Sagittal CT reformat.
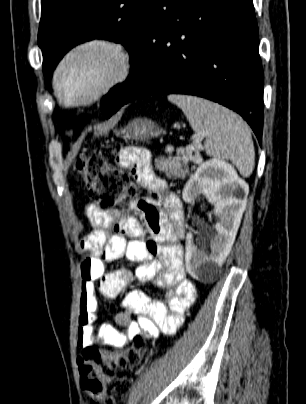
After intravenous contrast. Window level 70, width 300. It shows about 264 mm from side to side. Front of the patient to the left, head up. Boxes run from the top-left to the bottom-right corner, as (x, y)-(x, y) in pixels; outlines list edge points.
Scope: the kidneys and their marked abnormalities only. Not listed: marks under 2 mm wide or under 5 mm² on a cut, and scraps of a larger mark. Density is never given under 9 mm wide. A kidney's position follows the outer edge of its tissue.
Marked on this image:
Left kidney tissue: outline (211, 158) (221, 160) (223, 162) (229, 162) (229, 164) (234, 168) (236, 173) (248, 183) (249, 197) (246, 211) (244, 216) (242, 217) (239, 230) (235, 238) (235, 242) (231, 251) (227, 255) (223, 265) (220, 266) (211, 261) (205, 261) (196, 271) (196, 280) (191, 277) (185, 266) (185, 239) (188, 233) (191, 230) (194, 230) (194, 237) (196, 241) (200, 244) (205, 244) (207, 246) (208, 245) (210, 236) (216, 232) (218, 217) (214, 212) (214, 208) (205, 197) (199, 197) (193, 204) (188, 204) (183, 200) (182, 192) (185, 183) (190, 178) (190, 176) (196, 171) (197, 167).
Focal lesion of the left kidney, lower pole, 23 by 20 mm, outline (204, 261) (212, 261) (214, 263) (217, 263) (221, 266) (223, 270) (221, 276) (213, 284) (203, 284) (198, 282) (197, 280) (197, 272) (196, 271); average density 10 HU, near water density. 13 by 12 mm focal lesion of the left kidney, posterior part, at (231, 185)-(247, 202); mean about 5 HU, close to water in density.
Summary: two marked focal lesions; the largest, on the left, measures 23 by 20 mm.